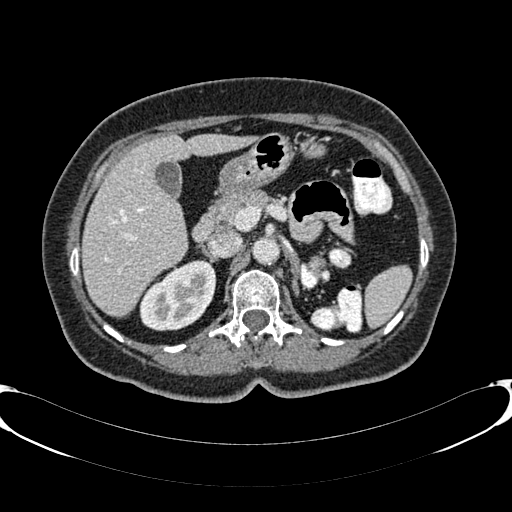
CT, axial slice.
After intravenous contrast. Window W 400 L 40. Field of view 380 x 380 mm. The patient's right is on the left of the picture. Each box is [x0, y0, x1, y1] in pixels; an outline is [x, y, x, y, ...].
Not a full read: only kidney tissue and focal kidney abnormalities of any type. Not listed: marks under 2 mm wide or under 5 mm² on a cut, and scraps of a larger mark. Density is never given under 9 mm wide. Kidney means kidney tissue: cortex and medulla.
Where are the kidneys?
The right renal parenchyma is at [138, 259, 218, 333]; the slice crosses its upper pole. No left kidney on this image.
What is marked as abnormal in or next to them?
No focal abnormality is marked in the right kidney on this image.